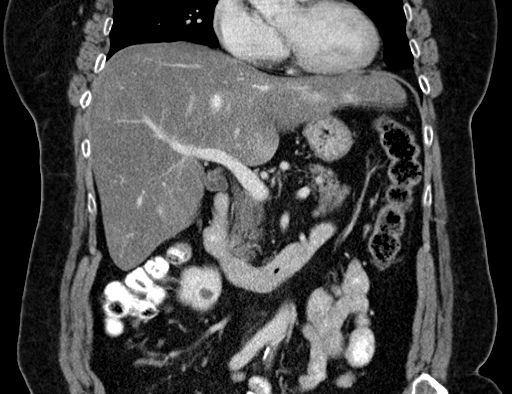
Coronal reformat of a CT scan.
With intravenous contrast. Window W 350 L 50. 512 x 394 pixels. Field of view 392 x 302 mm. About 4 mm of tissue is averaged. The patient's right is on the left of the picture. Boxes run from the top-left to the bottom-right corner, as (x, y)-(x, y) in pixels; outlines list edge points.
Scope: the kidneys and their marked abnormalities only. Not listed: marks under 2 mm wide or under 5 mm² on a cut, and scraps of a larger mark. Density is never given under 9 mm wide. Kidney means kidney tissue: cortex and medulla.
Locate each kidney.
Right kidney (177, 265)-(222, 313). No left kidney on this image.
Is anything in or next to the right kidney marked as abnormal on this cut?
Yes. Abnormality of the right kidney, 10 mm, at (199, 287)-(214, 300).
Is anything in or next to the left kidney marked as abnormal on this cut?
No.